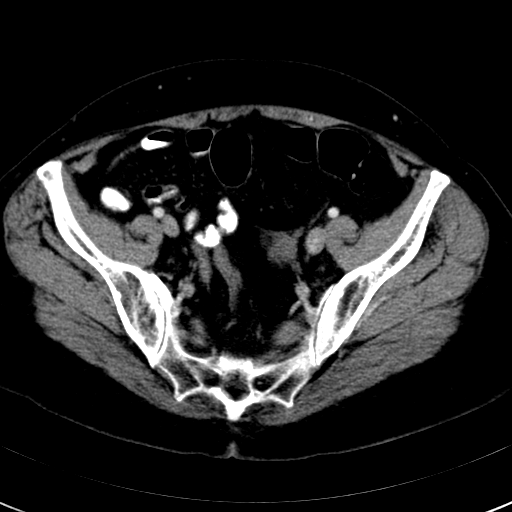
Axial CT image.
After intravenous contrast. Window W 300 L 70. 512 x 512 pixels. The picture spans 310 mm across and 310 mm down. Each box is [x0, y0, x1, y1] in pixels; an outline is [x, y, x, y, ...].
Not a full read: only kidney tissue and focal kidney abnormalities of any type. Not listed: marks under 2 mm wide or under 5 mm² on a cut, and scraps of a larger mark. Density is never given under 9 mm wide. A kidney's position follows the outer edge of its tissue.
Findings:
No kidney is on this slice, which lies about 13 cm below the level of the kidneys.